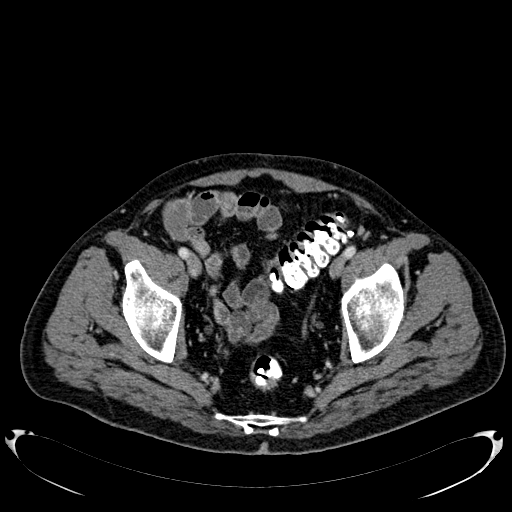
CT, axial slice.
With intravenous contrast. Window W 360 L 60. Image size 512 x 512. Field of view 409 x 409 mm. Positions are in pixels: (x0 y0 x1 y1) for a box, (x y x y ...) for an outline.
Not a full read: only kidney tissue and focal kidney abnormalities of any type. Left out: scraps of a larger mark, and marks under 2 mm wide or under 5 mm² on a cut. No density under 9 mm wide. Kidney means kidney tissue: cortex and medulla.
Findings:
This slice is about 15 cm below the level of the kidneys and shows no kidney.